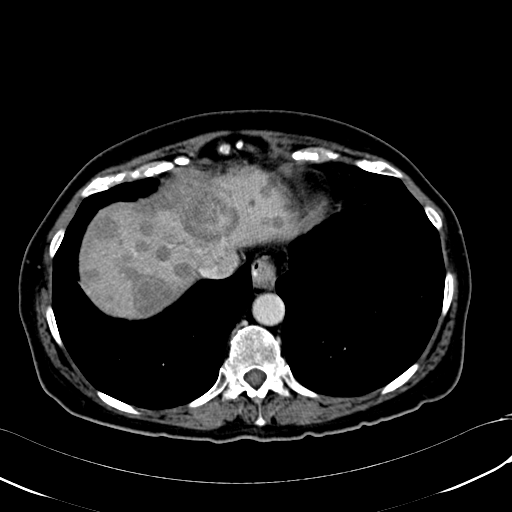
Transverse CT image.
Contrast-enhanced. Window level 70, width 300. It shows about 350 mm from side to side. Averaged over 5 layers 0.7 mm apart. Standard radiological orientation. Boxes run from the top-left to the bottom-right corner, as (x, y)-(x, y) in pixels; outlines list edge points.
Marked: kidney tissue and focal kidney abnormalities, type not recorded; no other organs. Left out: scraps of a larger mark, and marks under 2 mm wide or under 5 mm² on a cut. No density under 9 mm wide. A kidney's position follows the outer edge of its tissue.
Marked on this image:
This slice is roughly 5 cm above the level of the kidneys and shows no kidney.